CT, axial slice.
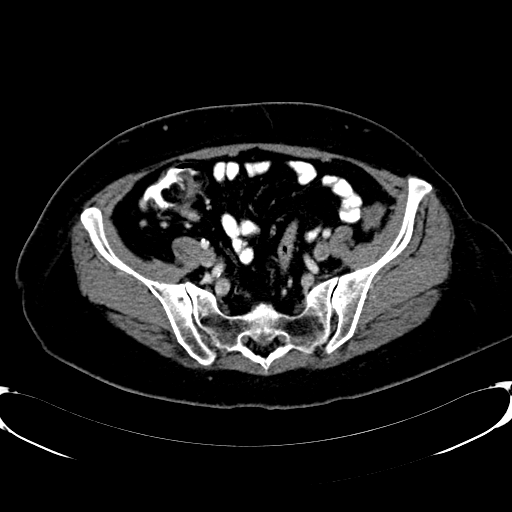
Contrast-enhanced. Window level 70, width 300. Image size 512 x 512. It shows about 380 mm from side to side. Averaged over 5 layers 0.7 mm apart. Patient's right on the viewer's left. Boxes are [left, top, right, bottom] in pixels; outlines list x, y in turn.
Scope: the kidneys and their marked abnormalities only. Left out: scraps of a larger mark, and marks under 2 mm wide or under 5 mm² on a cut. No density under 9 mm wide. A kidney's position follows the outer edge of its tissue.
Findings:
No kidney is on this slice, which lies roughly 7 cm below the level of the kidney.